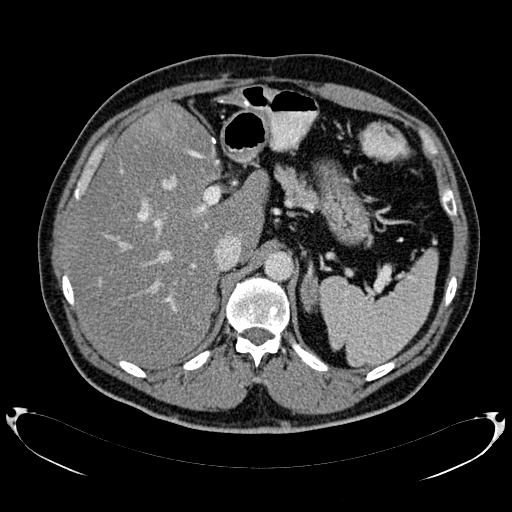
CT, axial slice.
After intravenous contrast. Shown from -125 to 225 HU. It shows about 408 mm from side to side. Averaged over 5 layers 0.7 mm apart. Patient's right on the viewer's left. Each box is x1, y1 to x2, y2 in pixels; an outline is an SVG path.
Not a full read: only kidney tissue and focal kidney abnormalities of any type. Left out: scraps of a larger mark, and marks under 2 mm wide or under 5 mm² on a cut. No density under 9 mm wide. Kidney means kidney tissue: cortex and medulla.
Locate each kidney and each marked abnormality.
The slice lies above the level of the kidneys, by roughly 3 cm; no kidney tissue is cut.